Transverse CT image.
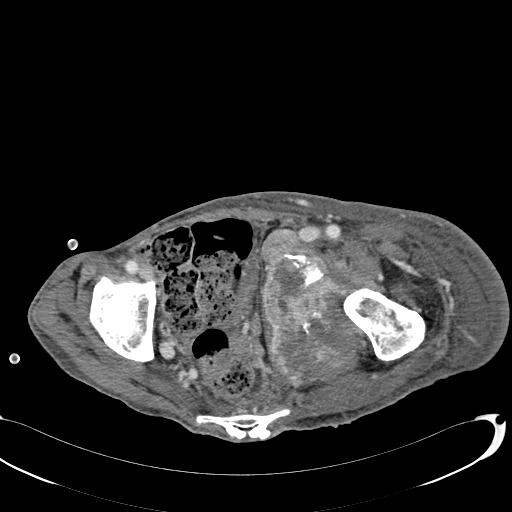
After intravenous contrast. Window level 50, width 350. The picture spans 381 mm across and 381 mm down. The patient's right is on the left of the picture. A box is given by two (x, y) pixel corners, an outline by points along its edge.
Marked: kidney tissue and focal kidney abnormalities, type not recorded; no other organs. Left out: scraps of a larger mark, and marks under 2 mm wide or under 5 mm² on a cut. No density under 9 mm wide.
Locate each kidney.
No kidney is on this slice, which lies about 10 cm below the level of the kidney.
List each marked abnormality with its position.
None.